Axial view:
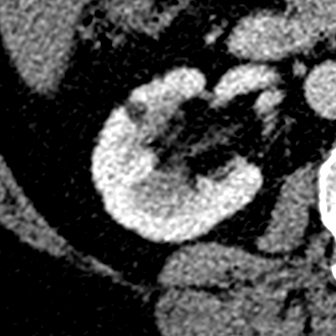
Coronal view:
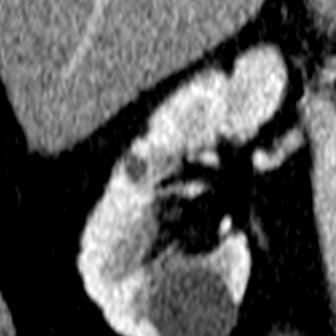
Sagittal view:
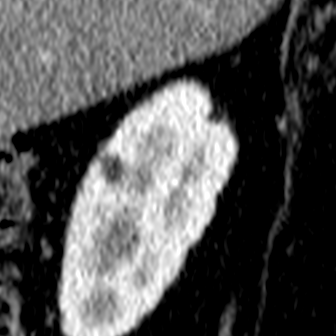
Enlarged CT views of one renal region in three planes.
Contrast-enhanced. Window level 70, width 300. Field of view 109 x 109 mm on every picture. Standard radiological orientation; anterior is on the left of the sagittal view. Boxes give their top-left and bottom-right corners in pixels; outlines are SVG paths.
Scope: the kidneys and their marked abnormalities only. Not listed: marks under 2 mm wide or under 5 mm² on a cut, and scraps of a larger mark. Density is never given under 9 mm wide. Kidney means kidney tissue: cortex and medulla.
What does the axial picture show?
Right kidney tissue: outline M176 68H190L193 71H201L205 80V89L204 92H199L191 97L185 98L170 115L164 132L158 133L151 140L148 148L154 155V168L156 170H177L183 173L192 185L197 178H213L216 175H222L233 164L234 160L238 159L241 164H249L258 168L261 184L247 207H242L228 218L217 221L215 225L204 234H198L195 237H185L183 239H154L140 231H133L123 226L121 222L108 211L105 195L99 189L95 188V177L92 174V152L95 147L100 144V134L108 123L109 116L114 111L124 108L127 115L137 122L136 125L141 127L146 121L148 104L143 100H136L131 97L132 93L141 87H146L151 82L155 81L158 76H163Z, at the level of its interpolar region.
[{"finding": "abnormality", "kidney": "right", "site": "anterior part", "size": "10 mm", "location": "x1=122 y1=96 x2=150 y2=129"}]
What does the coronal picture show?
Right kidney tissue: in two parts, outline M256 48H270L275 53L284 69V88L276 109L270 118L263 121L252 132L245 134L234 132L219 133L214 137L204 140L180 159L155 202L148 253L146 255V260L148 262L161 264V268L156 272L148 275L154 278L152 283L156 286L151 294L148 316L158 335H126L109 322L100 306L89 293L87 284L82 276L81 254L85 231L91 215L96 206L102 201L111 177L119 167L123 168V173L130 184H140L148 177L147 164L140 157L131 156L130 148L136 140L143 136L154 114L165 102L180 88L206 74H229L241 57Z and outline M227 235H242L245 237L250 258L247 286L241 303L238 306H235L233 302L231 289L226 284L224 276L220 272L198 265V260L203 259L210 253L219 241Z.
[{"finding": "abnormality", "kidney": "right", "site": "interpolar region", "size": "10 mm", "location": "x1=121 y1=155 x2=150 y2=186"},
{"finding": "abnormality", "kidney": "right", "notes": "partly outside the picture", "location": "x1=146 y1=262 x2=241 y2=335"}]
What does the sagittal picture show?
Right kidney tissue: outline M178 83H193L206 89L212 103L213 117L218 120L226 121L230 125L236 140V156L231 175L218 193L215 210L208 223L207 229L184 255L178 266V271L164 295L148 309L136 323L119 335H68L63 321L61 288L68 228L76 198L82 190V186L93 162L97 160L101 163L98 172L108 183L117 184L120 181L123 169L121 159L101 155L106 144L113 136L117 125L140 103L148 100L152 94L163 91L170 84Z.
[{"finding": "abnormality", "kidney": "right", "site": "anterior interpolar region", "size": "10 mm", "location": "x1=96 y1=155 x2=126 y2=186"}]
The abnormality at x1=122 y1=96 x2=150 y2=129 (axial), x1=121 y1=155 x2=150 y2=186 (coronal) and x1=96 y1=155 x2=126 y2=186 (sagittal) is one and the same: right kidney, anterior interpolar region, 8 mm wide, 9 mm deep and 9 mm tall on these cuts.